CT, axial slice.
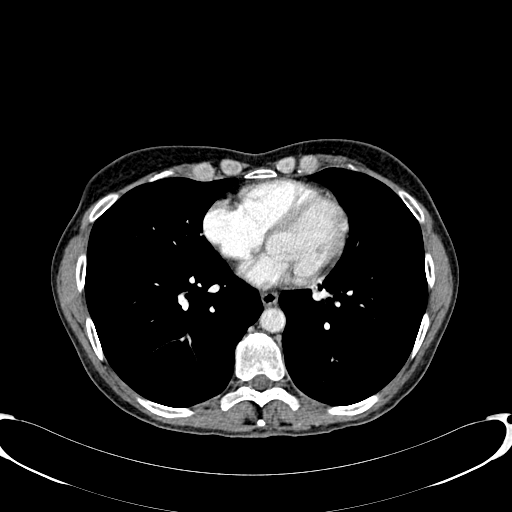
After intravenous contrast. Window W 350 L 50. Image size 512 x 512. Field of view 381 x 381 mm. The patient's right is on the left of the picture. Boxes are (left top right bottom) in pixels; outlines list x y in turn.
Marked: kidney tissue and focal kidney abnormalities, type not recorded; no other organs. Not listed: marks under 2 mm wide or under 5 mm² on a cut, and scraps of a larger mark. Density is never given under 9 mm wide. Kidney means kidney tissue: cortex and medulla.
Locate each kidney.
This slice is roughly 9 cm above the level of the kidneys and shows no kidney.
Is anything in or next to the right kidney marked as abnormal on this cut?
No.
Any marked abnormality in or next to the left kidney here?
No.